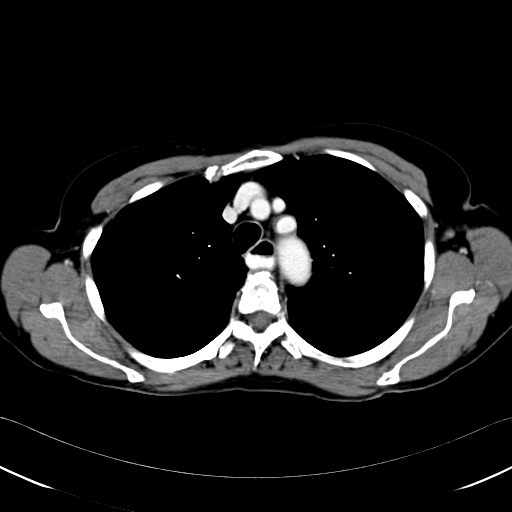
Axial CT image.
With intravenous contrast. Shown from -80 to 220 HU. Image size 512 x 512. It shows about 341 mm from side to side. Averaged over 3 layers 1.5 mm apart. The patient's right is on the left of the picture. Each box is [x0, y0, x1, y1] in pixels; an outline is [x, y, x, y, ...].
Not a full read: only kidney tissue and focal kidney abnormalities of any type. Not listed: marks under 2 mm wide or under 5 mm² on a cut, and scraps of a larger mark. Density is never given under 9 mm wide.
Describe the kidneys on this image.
The slice lies above the level of the kidneys, by roughly 17 cm; no kidney tissue is cut.